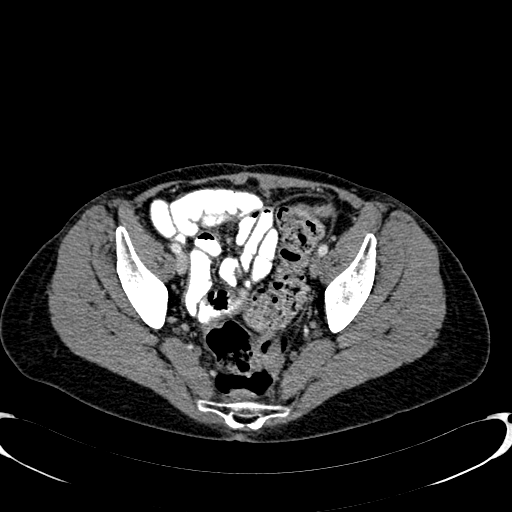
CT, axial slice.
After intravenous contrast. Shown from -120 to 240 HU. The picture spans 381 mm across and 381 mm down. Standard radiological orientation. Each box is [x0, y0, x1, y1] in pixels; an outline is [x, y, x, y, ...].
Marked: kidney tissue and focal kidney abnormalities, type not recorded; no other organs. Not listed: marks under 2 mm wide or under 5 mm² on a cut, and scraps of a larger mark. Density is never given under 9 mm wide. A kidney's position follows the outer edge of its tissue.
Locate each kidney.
No kidney is on this slice, which lies roughly 13 cm below the level of the kidneys.
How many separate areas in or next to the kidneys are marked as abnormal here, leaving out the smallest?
None.